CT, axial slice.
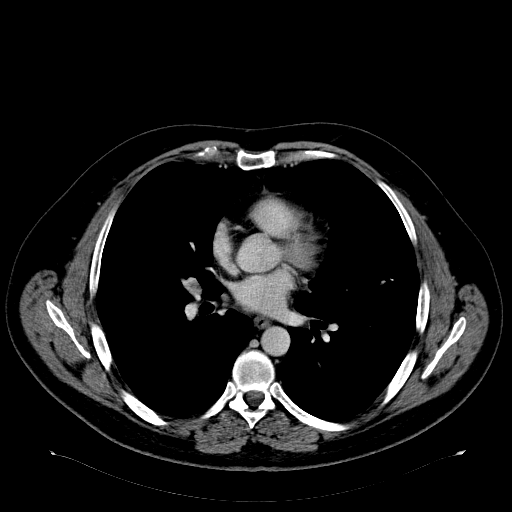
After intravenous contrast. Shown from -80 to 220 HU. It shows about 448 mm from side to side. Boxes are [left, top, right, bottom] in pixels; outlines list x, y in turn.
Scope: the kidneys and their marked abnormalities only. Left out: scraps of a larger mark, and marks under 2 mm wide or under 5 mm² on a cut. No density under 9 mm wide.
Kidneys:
The slice lies above the level of the kidneys, by roughly 13 cm; no kidney tissue is cut.